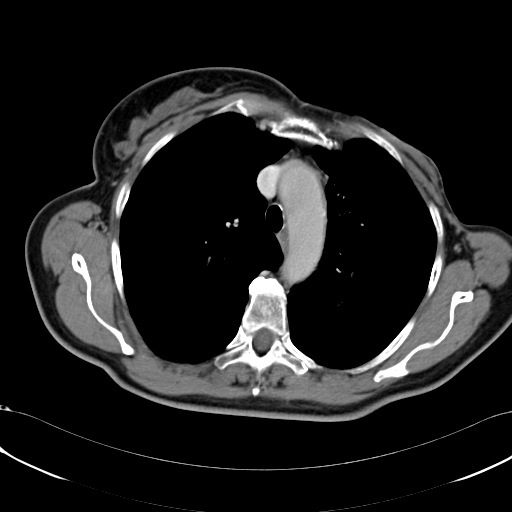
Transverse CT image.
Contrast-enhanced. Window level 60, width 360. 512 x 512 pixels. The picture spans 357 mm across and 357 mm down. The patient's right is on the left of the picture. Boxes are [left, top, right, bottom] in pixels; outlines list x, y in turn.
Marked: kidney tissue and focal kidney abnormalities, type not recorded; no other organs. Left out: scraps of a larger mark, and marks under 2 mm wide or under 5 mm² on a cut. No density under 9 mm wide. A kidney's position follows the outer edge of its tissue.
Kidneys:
No kidney is on this slice, which lies roughly 21 cm above the level of the kidneys.